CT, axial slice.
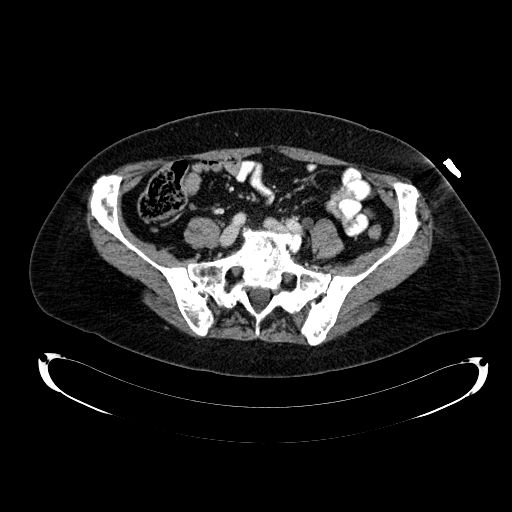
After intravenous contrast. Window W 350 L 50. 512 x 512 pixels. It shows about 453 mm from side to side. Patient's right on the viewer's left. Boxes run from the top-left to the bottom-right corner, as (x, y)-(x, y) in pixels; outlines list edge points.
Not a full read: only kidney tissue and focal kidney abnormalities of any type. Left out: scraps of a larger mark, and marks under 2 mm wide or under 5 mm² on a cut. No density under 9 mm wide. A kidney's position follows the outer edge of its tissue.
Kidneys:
This slice is about 5 cm below the level of the kidneys and shows no kidney.